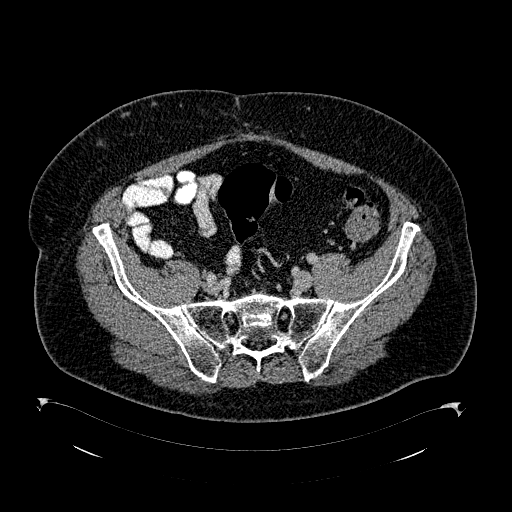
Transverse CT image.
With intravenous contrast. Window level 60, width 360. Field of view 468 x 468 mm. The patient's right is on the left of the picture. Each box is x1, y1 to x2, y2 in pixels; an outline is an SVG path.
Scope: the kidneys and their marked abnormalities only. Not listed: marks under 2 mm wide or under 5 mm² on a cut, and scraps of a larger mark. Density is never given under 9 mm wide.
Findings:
No kidney is on this slice, which lies about 12 cm below the level of the kidneys.